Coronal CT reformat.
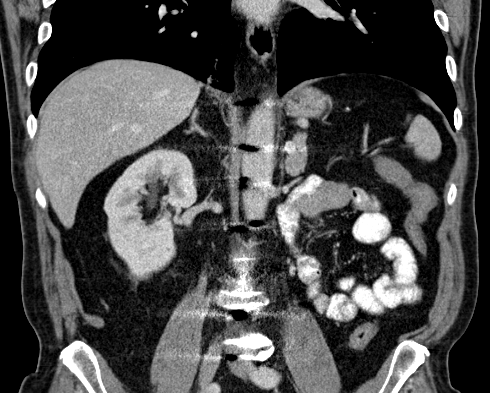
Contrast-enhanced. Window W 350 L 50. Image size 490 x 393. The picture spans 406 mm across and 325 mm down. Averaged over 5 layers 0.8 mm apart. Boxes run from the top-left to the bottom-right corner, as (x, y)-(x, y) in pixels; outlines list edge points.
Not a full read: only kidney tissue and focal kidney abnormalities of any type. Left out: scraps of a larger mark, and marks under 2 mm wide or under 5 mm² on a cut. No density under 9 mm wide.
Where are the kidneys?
Right kidney (103, 148)-(198, 278). There is no left kidney.
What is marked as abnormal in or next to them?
None to list on this cut.